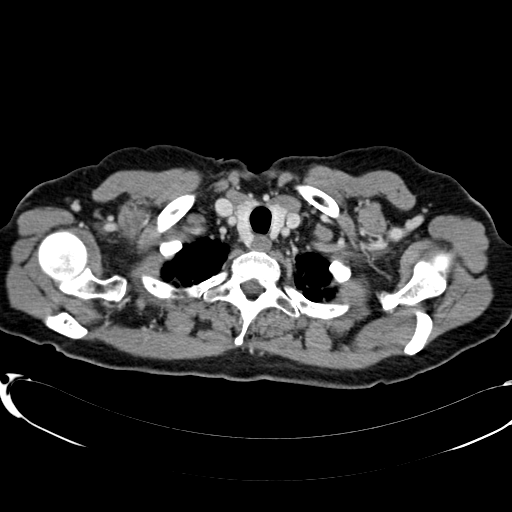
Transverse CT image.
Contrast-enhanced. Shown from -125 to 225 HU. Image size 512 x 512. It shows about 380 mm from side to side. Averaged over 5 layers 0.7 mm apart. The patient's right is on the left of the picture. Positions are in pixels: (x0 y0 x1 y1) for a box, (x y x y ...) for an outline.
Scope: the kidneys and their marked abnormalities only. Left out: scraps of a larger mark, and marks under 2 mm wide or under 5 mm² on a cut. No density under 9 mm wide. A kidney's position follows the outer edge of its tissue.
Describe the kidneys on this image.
No kidney is on this slice, which lies roughly 28 cm above the level of the kidneys.